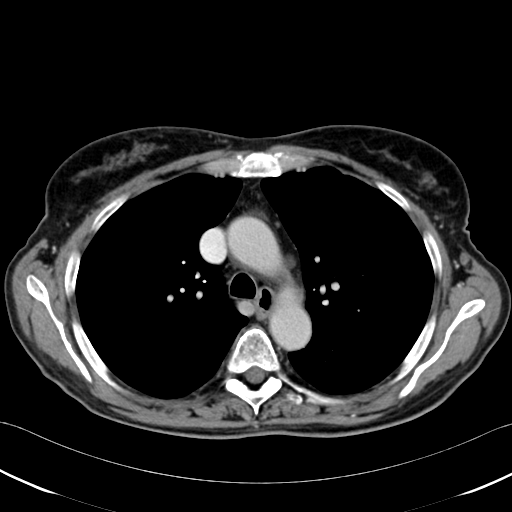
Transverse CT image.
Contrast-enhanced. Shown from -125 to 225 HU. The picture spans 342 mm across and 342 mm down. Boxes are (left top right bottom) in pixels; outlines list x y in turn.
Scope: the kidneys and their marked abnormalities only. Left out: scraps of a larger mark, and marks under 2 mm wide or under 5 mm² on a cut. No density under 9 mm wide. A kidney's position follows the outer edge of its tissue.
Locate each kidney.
No kidney is on this slice, which lies roughly 18 cm above the level of the kidneys.
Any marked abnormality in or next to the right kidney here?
No.
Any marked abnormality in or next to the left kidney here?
No.